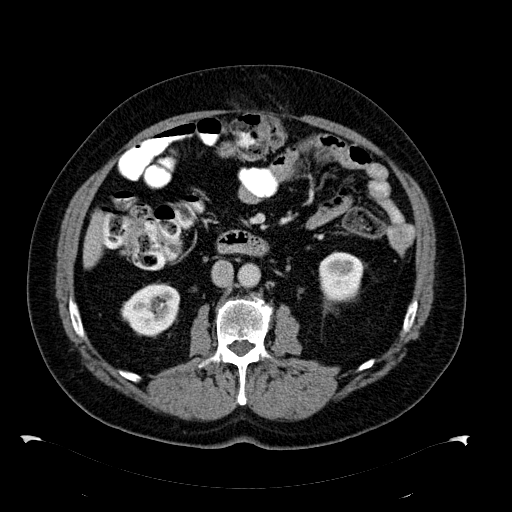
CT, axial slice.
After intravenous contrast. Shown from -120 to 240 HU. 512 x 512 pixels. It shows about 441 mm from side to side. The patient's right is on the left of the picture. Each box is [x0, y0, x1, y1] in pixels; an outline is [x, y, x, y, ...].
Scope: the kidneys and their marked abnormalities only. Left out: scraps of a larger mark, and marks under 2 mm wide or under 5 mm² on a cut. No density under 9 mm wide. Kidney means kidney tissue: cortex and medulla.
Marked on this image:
Right kidney tissue: [121, 282, 182, 338], cut through its lower pole. Left kidney tissue: [317, 250, 364, 303], at the level of its lower pole.
No focal abnormality is marked in either kidney on this image.